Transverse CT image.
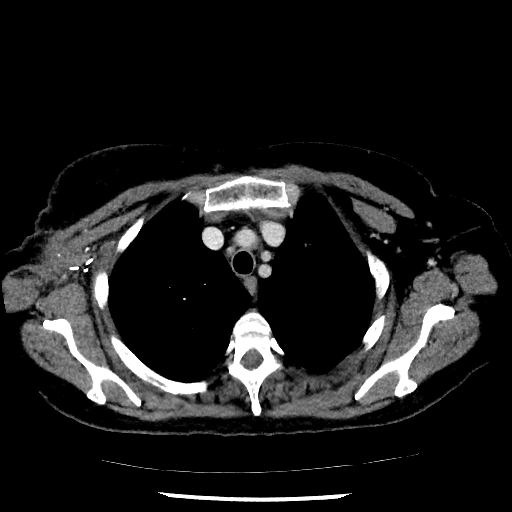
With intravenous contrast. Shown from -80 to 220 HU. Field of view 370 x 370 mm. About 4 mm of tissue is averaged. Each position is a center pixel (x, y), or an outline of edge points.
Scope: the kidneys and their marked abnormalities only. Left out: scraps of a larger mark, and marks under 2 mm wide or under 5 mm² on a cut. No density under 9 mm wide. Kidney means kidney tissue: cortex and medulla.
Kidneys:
The slice lies above the level of the kidneys, by about 23 cm; no kidney tissue is cut.